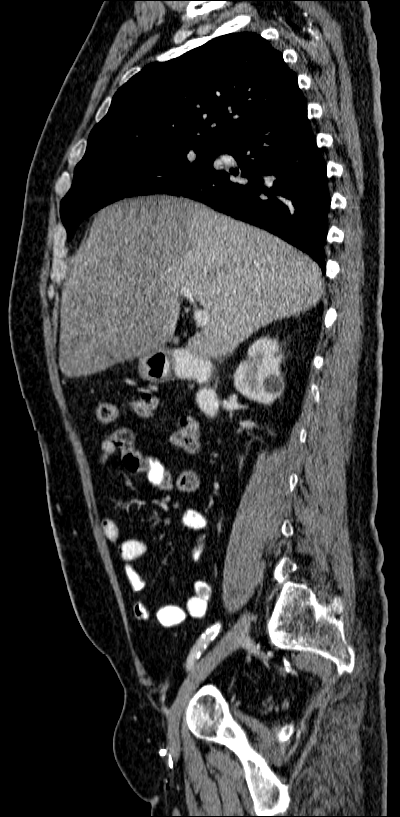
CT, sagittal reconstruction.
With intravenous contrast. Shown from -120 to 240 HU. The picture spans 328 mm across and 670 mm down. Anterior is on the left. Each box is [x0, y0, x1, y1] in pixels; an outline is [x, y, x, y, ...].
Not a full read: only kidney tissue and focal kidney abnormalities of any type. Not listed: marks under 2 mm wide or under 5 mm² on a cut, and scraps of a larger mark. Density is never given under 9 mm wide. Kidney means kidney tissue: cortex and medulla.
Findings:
Right kidney tissue: outline [264, 337, 274, 340, 278, 344, 281, 355, 279, 373, 282, 375, 283, 380, 275, 375, 269, 375, 265, 378, 262, 385, 262, 388, 264, 391, 276, 395, 270, 404, 264, 404, 262, 402, 257, 402, 254, 400, 248, 400, 241, 395, 235, 386, 235, 375, 237, 368, 246, 359, 247, 353, 254, 342, 256, 342, 259, 338].
18 by 16 mm lesion of the right kidney, posterior part, at [260, 374, 285, 396]; average density 10 HU, darker than the nearby kidney tissue (about 120 HU).